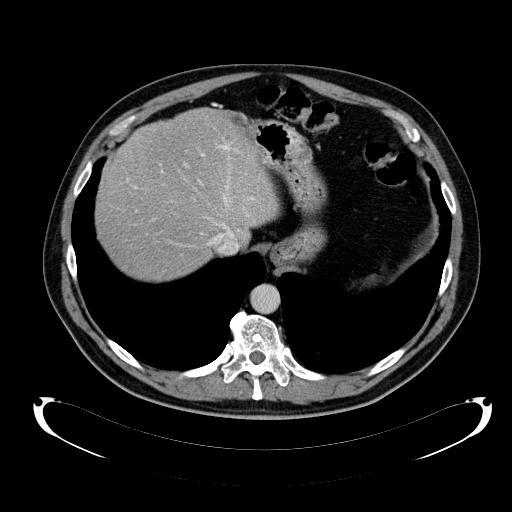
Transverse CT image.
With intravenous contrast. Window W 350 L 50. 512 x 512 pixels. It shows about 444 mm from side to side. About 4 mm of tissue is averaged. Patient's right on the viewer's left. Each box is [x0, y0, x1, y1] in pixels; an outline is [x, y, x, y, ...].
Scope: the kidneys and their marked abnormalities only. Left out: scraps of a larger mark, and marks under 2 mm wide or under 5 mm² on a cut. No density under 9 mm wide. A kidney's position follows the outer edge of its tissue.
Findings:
No kidney is on this slice, which lies about 6 cm above the level of the kidneys.